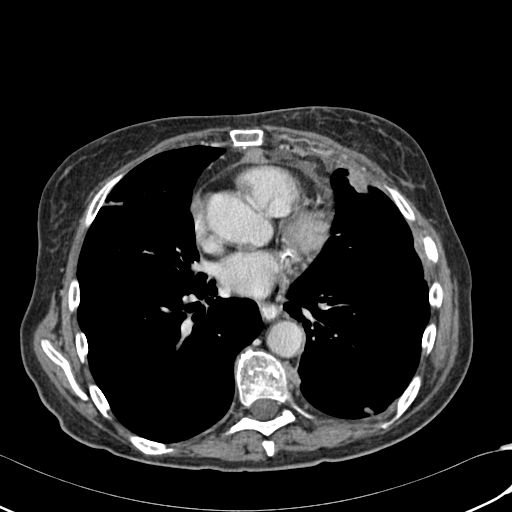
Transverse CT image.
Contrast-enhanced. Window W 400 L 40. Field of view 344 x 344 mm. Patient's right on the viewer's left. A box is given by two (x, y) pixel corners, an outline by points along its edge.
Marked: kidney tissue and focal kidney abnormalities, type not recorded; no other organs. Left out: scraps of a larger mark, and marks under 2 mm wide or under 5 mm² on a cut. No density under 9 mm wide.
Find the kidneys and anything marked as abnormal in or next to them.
No kidney is on this slice, which lies roughly 10 cm above the level of the kidneys.